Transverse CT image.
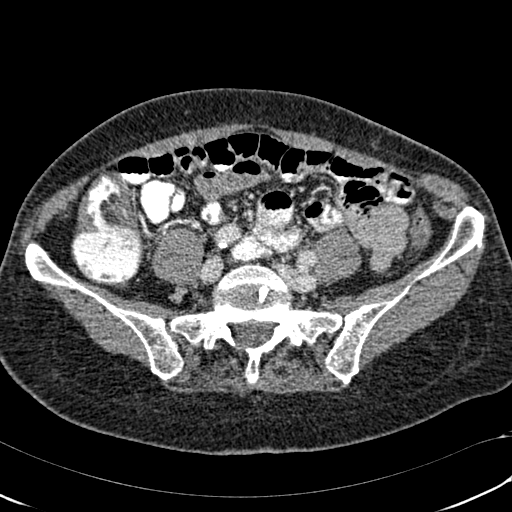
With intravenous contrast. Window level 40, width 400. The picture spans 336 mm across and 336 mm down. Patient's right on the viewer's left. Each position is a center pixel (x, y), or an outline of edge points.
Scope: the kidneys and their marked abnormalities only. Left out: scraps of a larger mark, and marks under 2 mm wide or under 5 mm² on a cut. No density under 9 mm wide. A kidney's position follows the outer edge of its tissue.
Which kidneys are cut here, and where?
The slice lies below the level of the kidneys, by about 5 cm; no kidney tissue is cut.
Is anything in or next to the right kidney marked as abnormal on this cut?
No.
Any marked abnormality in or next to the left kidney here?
No.